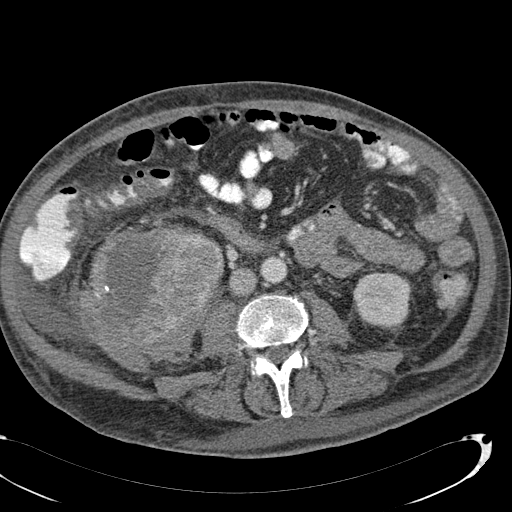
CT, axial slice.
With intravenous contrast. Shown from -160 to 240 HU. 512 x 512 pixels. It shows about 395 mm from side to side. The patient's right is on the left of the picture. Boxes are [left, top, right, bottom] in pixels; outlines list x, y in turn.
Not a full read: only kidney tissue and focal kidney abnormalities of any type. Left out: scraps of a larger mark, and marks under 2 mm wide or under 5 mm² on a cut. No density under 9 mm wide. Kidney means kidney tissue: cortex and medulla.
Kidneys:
No right kidney tissue is outlined on this cut, only the focal lesion. Left kidney tissue: outline [372, 273, 393, 273, 394, 275, 401, 276, 410, 285, 410, 301, 408, 302, 408, 314, 407, 318, 404, 320, 403, 323, 391, 328, 381, 327, 380, 325, 373, 325, 367, 323, 360, 316, 358, 309, 356, 308, 354, 298, 355, 288, 358, 285, 360, 279, 362, 279, 364, 276, 371, 275], cut through its lower pole.
123 x 115 mm focal lesion of the right kidney, outline [130, 226, 137, 226, 142, 228, 172, 227, 189, 229, 203, 234, 214, 241, 219, 246, 222, 251, 224, 261, 224, 271, 222, 275, 218, 299, 209, 310, 204, 323, 191, 337, 189, 343, 189, 355, 187, 359, 182, 362, 173, 361, 158, 363, 149, 370, 141, 373, 130, 371, 106, 356, 99, 347, 86, 335, 80, 323, 81, 296, 84, 290, 85, 282, 89, 280, 90, 269, 97, 248, 101, 244, 108, 232, 115, 232, 119, 229]; mean about 45 HU.
No focal lesion is recorded in the left kidney on this cut.